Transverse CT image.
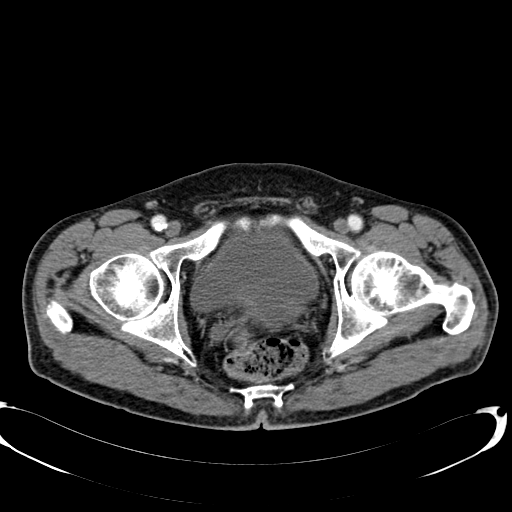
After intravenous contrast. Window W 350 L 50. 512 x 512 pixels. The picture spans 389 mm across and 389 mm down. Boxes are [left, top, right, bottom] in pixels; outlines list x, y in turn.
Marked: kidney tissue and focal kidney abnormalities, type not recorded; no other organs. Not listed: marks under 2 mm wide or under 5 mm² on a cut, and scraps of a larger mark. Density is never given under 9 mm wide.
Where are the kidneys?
This slice is roughly 18 cm below the level of the kidney and shows no kidney.
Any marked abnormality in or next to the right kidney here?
No.
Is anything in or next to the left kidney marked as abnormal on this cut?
No.